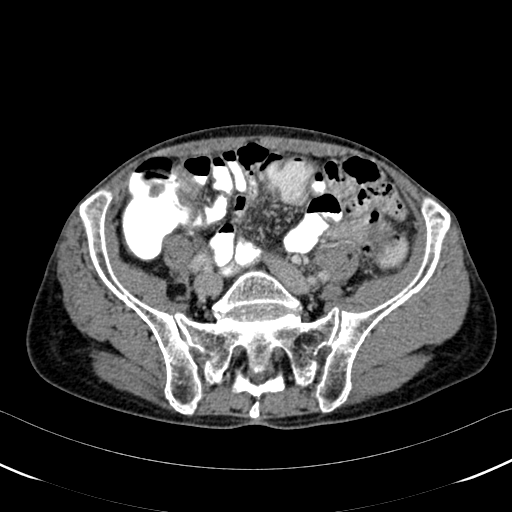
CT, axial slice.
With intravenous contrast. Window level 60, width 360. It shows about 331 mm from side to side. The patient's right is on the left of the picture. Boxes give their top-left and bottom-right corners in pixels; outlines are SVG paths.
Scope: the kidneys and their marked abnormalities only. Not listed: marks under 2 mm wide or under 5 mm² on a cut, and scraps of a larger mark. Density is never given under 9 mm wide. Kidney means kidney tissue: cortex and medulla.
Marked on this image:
The slice lies below the level of the kidneys, by less than 3 cm; no kidney tissue is cut.